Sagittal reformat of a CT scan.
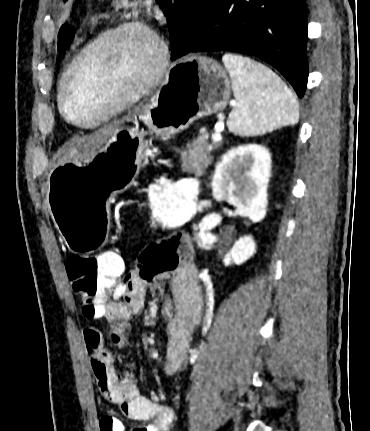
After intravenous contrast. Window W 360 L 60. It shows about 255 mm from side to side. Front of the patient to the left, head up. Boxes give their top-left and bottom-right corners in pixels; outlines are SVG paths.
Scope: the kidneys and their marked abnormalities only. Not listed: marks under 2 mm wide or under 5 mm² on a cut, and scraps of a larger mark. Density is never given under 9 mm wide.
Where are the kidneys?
Left kidney tissue: in two parts, outline M242 144L265 145L271 156V173L267 190V210L265 212L264 218L257 222L249 221L242 216H239L232 204L226 201H217L213 197L212 193V178L218 163L229 150Z and outline M244 236H249L254 240L255 253L247 261L243 262L240 265H234L232 263L230 265H224L223 264V257L233 247V244L235 241L239 237Z.
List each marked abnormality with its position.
Focal abnormality of the left kidney, at x1=217 y1=156 x2=223 y2=164; under 5 mm on this cut.